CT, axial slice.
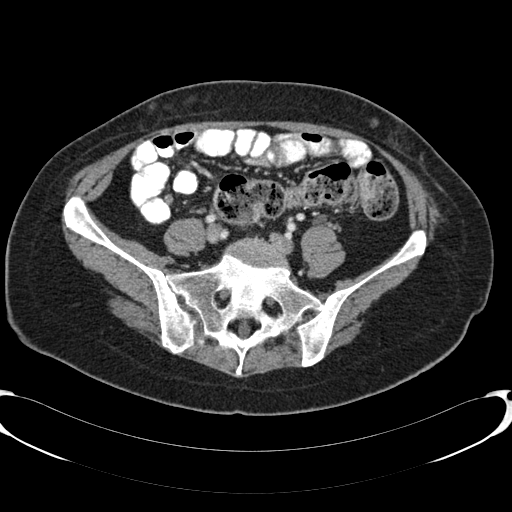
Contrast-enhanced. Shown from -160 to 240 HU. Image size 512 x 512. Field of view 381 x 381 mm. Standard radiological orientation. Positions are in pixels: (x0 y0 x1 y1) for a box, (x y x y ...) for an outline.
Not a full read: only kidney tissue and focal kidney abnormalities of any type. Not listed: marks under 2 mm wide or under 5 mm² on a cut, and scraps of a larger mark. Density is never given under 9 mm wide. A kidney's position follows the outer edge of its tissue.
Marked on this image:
This slice is roughly 6 cm below the level of the kidneys and shows no kidney.